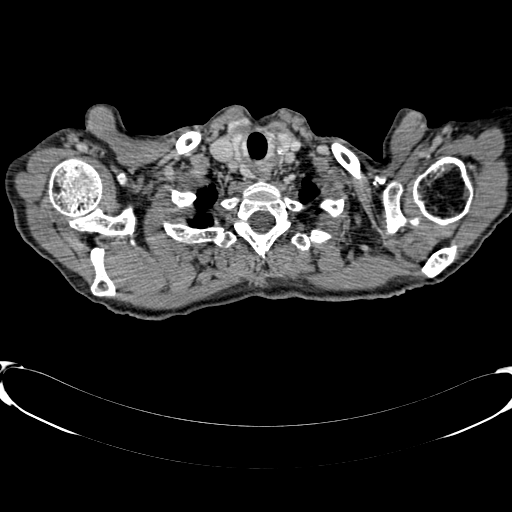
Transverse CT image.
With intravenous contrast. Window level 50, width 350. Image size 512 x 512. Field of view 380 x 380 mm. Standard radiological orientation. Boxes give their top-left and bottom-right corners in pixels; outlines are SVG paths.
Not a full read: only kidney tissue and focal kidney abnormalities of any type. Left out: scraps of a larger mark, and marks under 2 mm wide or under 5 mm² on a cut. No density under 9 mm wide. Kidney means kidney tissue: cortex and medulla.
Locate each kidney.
The slice lies above the level of the kidneys, by roughly 23 cm; no kidney tissue is cut.
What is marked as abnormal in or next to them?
None.